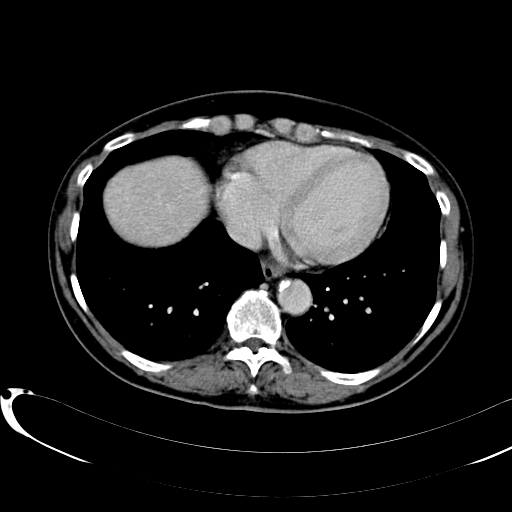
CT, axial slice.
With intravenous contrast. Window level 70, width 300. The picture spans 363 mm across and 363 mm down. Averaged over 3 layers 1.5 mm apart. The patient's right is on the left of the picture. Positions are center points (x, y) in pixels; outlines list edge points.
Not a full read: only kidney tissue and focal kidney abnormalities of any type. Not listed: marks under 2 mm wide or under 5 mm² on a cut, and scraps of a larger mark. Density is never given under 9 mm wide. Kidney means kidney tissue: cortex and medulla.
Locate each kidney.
The slice lies above the level of the kidneys, by about 7 cm; no kidney tissue is cut.
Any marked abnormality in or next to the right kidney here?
No.
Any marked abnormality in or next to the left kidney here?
No.